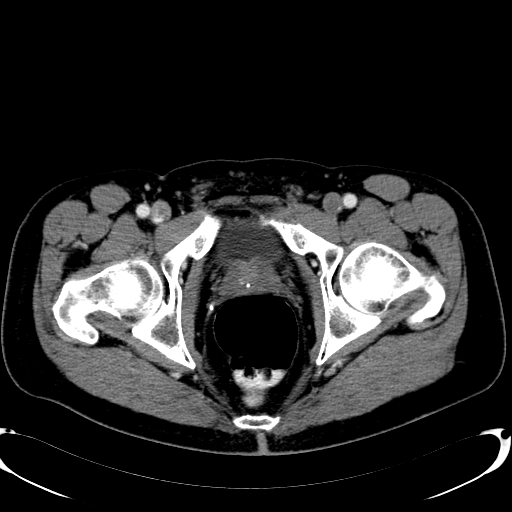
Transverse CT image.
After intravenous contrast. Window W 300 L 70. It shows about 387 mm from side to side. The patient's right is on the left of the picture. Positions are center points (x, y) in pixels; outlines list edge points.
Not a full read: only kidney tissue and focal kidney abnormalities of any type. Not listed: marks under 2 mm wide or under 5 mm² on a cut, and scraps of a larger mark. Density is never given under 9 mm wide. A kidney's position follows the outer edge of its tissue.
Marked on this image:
No kidney is on this slice, which lies roughly 23 cm below the level of the kidney.